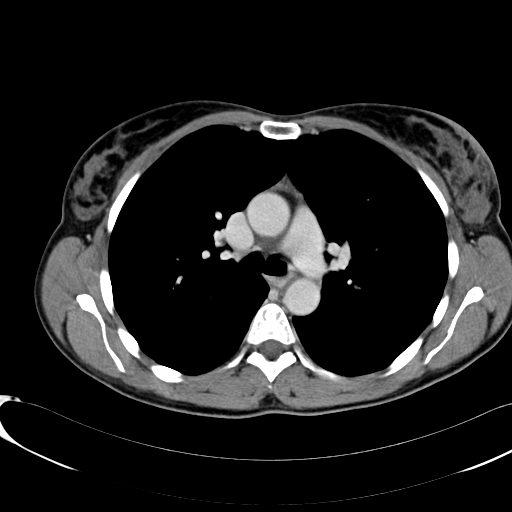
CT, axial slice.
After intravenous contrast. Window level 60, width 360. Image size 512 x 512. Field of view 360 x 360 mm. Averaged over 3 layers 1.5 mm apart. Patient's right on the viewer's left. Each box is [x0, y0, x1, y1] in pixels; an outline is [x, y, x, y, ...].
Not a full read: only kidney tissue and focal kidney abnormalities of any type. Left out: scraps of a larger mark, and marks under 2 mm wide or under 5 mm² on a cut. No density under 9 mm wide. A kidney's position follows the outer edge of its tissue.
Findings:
This slice is about 14 cm above the level of the kidneys and shows no kidney.